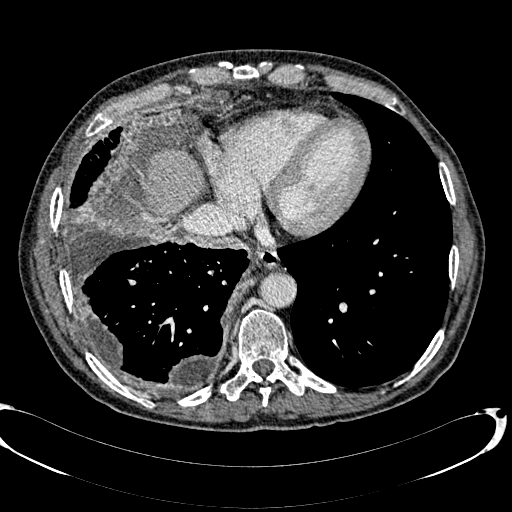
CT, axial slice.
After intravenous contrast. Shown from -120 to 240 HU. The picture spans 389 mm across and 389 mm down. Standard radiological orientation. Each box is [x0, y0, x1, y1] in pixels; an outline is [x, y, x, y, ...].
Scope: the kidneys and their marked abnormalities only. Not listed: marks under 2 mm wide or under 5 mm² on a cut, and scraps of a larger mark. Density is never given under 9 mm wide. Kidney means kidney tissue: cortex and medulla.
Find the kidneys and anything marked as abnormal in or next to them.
No kidney is on this slice, which lies about 7 cm above the level of the kidney.